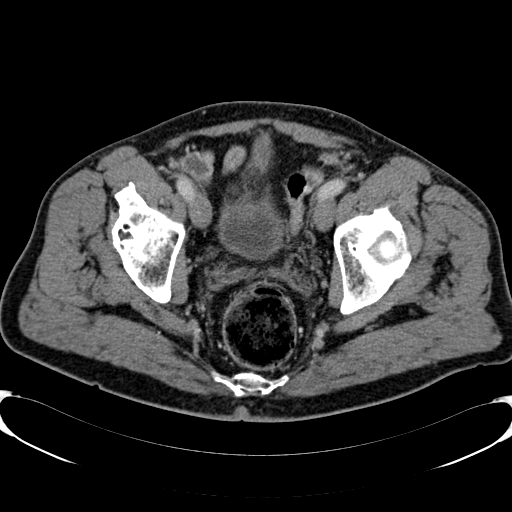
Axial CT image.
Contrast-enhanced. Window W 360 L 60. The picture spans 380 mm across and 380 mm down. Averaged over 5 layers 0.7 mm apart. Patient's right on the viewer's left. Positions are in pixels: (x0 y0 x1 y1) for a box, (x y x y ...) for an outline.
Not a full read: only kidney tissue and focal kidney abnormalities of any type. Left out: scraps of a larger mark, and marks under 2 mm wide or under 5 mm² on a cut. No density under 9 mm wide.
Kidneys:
The slice lies below the level of the kidneys, by roughly 14 cm; no kidney tissue is cut.